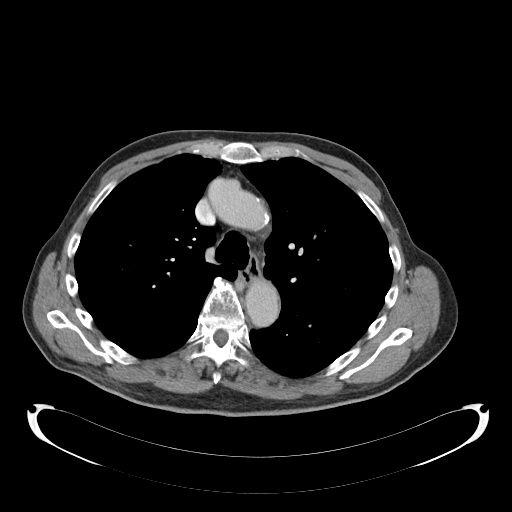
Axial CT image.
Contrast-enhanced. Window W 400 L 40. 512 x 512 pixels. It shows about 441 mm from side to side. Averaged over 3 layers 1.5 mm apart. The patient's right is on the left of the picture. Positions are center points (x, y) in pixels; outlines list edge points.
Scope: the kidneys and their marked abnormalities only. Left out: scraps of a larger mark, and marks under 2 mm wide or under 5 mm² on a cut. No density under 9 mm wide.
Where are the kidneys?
The slice lies above the level of the kidneys, by roughly 17 cm; no kidney tissue is cut.
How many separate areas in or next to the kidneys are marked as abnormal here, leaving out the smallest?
None.